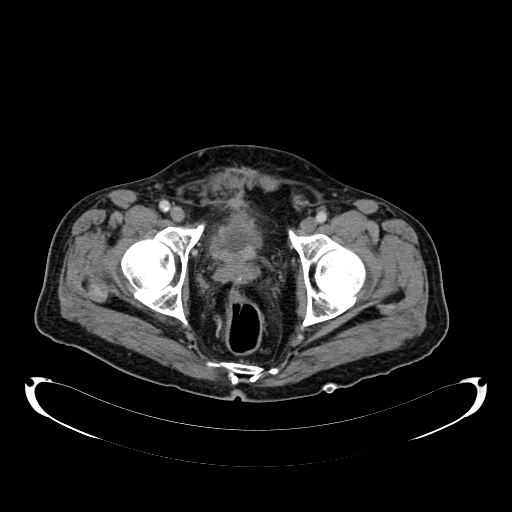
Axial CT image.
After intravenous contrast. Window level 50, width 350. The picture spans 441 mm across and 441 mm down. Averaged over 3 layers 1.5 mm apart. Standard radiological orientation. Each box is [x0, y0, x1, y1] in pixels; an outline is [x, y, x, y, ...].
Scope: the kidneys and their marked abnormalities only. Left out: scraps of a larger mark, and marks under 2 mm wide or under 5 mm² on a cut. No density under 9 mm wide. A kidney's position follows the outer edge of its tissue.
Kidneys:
No kidney is on this slice, which lies roughly 11 cm below the level of the kidneys.